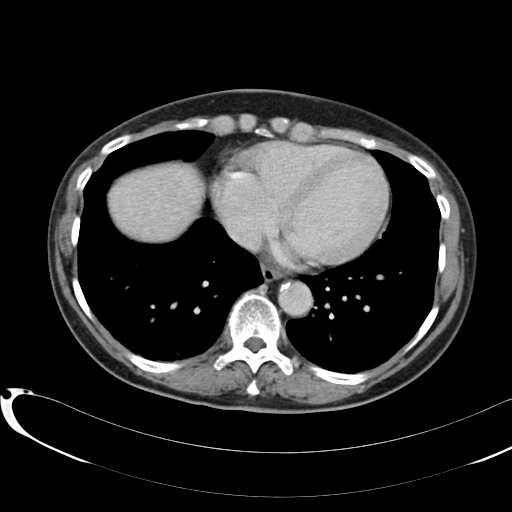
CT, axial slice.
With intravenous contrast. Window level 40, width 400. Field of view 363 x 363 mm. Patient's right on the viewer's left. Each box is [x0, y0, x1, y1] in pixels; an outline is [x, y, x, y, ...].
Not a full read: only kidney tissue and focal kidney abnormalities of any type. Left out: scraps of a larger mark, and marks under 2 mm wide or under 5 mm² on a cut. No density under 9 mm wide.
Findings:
No kidney is on this slice, which lies about 8 cm above the level of the kidneys.